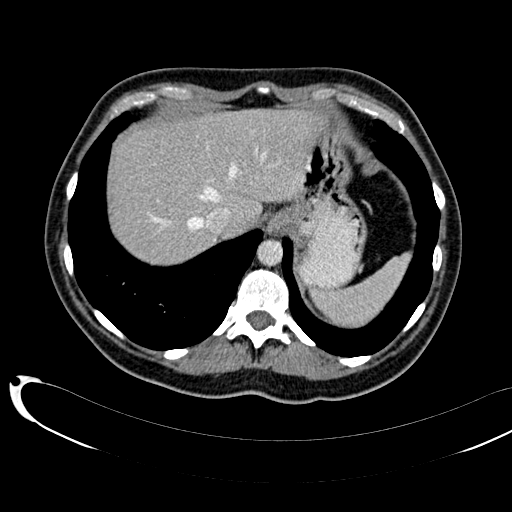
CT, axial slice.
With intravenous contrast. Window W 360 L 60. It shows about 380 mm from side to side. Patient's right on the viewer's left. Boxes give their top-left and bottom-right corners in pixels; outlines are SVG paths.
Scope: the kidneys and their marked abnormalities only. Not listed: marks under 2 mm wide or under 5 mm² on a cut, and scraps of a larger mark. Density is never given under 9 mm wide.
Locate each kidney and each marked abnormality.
The slice lies above the level of the kidneys, by about 3 cm; no kidney tissue is cut.